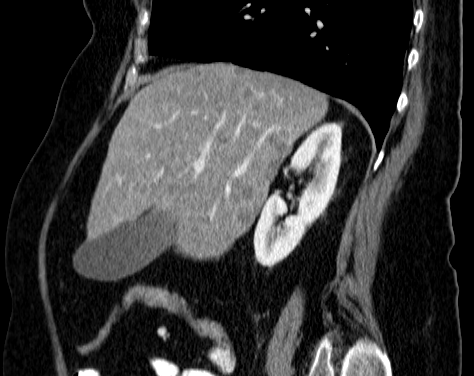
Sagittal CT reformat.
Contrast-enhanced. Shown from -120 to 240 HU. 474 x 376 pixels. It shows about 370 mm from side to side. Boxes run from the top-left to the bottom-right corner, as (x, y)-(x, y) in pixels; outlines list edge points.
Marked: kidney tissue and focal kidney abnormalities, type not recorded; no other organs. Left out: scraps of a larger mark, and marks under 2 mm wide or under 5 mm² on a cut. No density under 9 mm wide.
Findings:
Right kidney tissue: (252, 121)-(344, 269).
No focal abnormality is marked in the right kidney on this image.